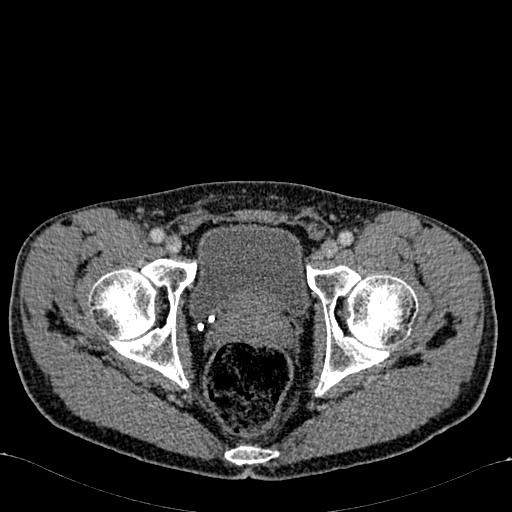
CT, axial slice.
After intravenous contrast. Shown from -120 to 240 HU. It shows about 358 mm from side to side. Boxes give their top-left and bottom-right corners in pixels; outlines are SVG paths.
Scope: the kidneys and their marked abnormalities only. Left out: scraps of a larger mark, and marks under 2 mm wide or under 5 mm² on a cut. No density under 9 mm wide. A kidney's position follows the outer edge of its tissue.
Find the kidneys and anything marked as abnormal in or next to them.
The slice lies below the level of the kidney, by about 17 cm; no kidney tissue is cut.